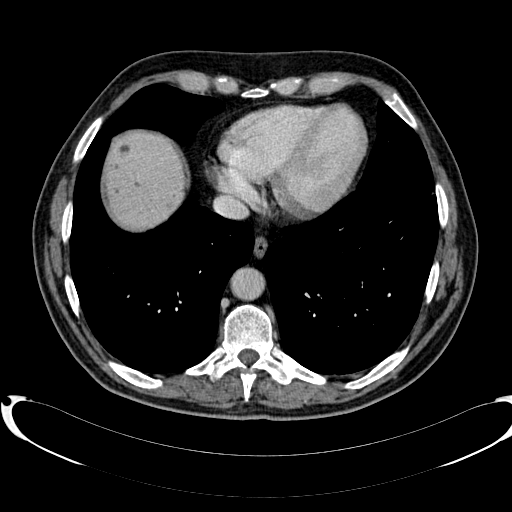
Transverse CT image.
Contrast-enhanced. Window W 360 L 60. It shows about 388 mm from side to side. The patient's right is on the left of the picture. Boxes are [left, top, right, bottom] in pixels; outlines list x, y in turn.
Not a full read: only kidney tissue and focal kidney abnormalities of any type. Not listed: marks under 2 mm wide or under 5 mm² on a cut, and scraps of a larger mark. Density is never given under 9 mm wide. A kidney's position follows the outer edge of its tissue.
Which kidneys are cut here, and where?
No kidney is on this slice, which lies about 9 cm above the level of the kidneys.
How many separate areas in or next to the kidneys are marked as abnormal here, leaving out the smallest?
None.